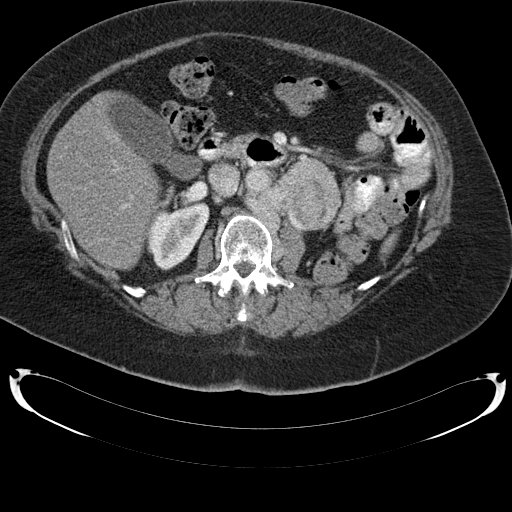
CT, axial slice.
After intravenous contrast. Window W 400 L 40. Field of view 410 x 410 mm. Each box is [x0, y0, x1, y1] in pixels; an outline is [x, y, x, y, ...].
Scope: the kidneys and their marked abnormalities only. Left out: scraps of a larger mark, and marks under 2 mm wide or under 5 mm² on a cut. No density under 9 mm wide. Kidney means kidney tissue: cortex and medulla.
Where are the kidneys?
Right kidney tissue: in two parts, outline [195, 204, 203, 204, 207, 206, 209, 209, 208, 219, 203, 232, 199, 236, 185, 258, 177, 262, 174, 266, 170, 268, 164, 269, 159, 267, 154, 262, 154, 258, 149, 250, 152, 234, 152, 226, 155, 219, 159, 215, 165, 213, 167, 208, 167, 212, 169, 214, 175, 214, 178, 212, 177, 210, 185, 208, 182, 206, 193, 206] and [162, 184, 176, 205]. The left kidney is not seen on this cut.
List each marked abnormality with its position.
No focal abnormality is marked in the right kidney on this image.